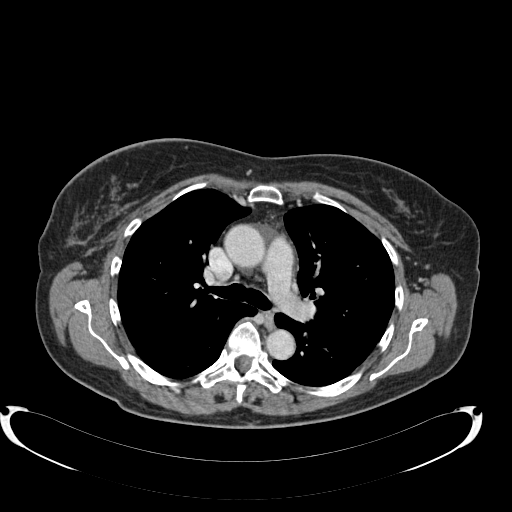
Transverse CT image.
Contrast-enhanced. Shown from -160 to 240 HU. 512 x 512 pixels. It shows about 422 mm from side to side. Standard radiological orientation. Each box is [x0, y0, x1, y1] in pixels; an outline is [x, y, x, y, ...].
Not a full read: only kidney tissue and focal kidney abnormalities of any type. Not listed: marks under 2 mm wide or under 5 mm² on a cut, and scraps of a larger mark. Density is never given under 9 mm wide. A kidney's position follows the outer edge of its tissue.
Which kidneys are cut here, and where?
This slice is about 15 cm above the level of the kidneys and shows no kidney.
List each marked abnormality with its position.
None.